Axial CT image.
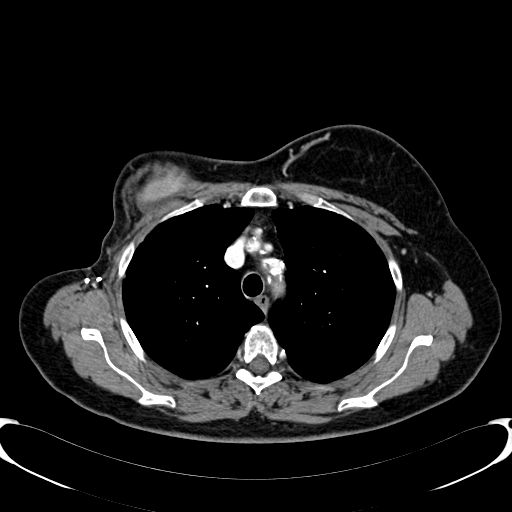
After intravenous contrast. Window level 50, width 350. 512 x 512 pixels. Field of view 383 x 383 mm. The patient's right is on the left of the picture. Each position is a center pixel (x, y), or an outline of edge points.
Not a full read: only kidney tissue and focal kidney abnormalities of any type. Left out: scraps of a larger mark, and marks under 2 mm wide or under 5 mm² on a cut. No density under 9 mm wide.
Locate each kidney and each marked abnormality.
No kidney is on this slice, which lies roughly 21 cm above the level of the kidneys.